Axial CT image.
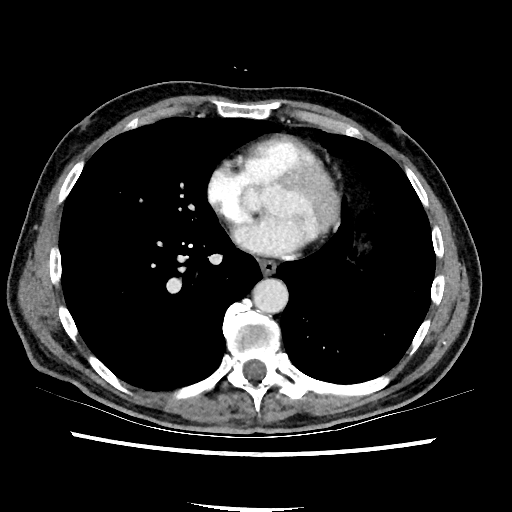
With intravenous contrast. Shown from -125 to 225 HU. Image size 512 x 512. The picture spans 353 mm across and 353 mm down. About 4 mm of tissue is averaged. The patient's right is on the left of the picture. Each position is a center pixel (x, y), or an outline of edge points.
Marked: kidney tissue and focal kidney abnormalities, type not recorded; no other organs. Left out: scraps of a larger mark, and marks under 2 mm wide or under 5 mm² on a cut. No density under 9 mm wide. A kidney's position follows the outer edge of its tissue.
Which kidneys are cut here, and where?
The slice lies above the level of the kidneys, by about 7 cm; no kidney tissue is cut.
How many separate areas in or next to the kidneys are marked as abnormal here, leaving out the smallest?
None.